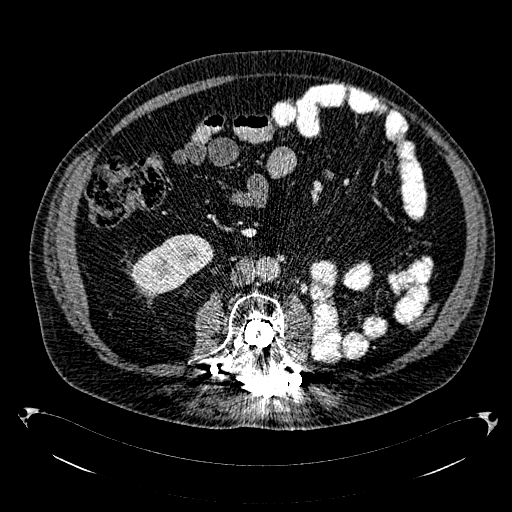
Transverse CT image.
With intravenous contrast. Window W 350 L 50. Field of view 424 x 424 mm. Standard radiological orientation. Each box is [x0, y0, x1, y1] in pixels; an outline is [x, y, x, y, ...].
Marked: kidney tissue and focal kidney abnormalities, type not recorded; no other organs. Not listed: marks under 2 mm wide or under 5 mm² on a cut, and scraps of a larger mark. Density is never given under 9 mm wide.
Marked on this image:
The right renal parenchyma is at [132, 233, 215, 296], cut through its lower pole. The left kidney is not seen on this cut.
No focal abnormality is marked in the right kidney on this image.